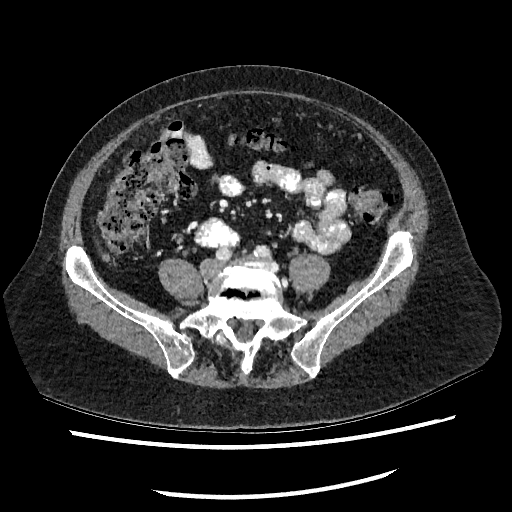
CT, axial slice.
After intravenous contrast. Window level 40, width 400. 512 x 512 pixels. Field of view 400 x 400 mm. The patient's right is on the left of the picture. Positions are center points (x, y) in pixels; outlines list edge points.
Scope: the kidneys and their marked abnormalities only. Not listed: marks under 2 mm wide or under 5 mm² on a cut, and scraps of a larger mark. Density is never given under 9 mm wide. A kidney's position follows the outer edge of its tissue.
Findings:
No kidney is on this slice, which lies less than 3 cm below the level of the kidneys.